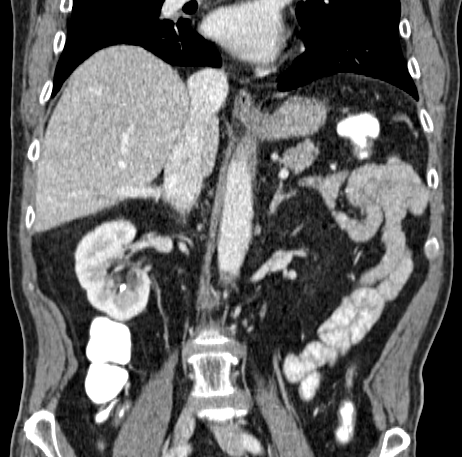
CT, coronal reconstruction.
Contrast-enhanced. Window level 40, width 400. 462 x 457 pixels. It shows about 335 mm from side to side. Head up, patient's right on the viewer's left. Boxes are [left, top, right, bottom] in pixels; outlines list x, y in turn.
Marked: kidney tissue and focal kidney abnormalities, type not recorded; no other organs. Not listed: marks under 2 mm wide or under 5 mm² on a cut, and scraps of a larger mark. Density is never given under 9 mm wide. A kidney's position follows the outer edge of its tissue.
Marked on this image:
Right kidney tissue: outline [112, 221, 127, 221, 135, 228, 135, 235, 132, 239, 131, 244, 126, 248, 123, 257, 117, 261, 114, 261, 108, 268, 108, 273, 117, 284, 117, 291, 123, 292, 127, 288, 128, 287, 126, 285, 128, 282, 135, 281, 137, 277, 136, 274, 140, 269, 145, 271, 150, 278, 149, 298, 144, 310, 139, 315, 136, 315, 128, 321, 115, 321, 113, 317, 99, 310, 89, 302, 87, 291, 80, 282, 75, 263, 77, 248, 82, 239, 99, 226, 103, 226]. The left kidney is not seen on this cut.
No focal lesion is recorded in the right kidney on this cut.